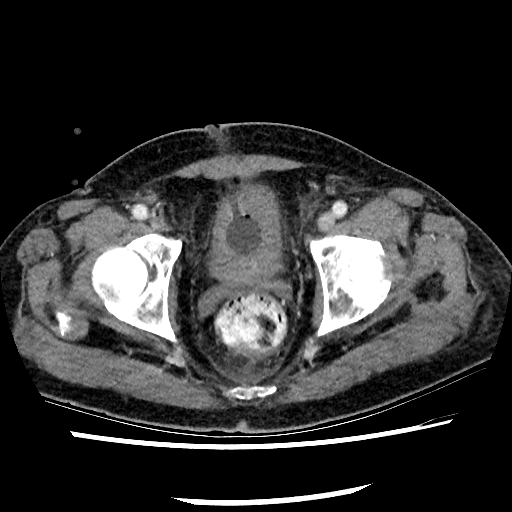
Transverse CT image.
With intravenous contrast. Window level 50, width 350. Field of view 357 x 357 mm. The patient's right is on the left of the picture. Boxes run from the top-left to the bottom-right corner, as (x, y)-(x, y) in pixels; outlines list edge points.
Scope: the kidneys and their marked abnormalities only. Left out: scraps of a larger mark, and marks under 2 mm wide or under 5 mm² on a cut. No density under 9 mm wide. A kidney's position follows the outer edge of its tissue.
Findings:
The slice lies below the level of the kidneys, by about 10 cm; no kidney tissue is cut.